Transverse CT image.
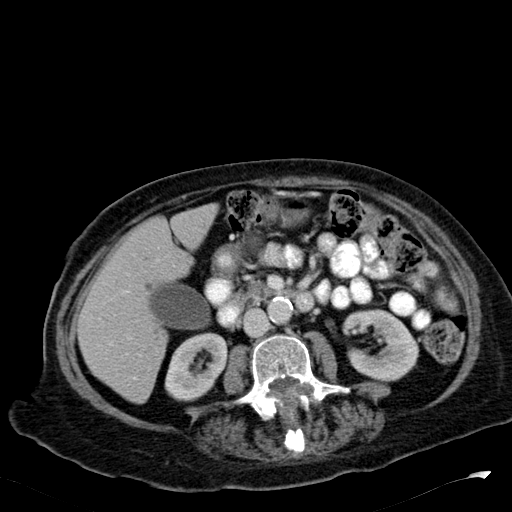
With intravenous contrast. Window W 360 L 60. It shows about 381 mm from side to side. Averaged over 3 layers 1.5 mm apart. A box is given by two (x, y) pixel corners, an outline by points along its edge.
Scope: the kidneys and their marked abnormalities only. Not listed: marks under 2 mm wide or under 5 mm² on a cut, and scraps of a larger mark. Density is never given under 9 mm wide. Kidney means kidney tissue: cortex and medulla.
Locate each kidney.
Right kidney (162, 331)-(229, 403). The left renal parenchyma is at (341, 308)-(421, 383); the slice crosses its mid portion.
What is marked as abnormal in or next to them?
No focal abnormality is marked in the left kidney on this image.